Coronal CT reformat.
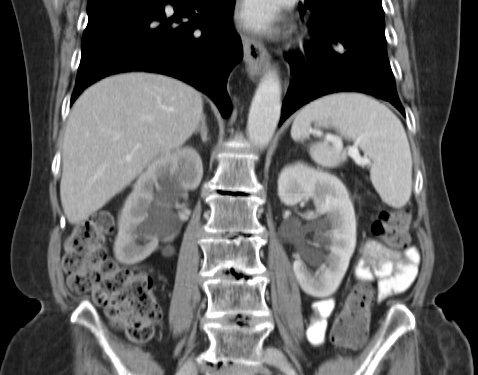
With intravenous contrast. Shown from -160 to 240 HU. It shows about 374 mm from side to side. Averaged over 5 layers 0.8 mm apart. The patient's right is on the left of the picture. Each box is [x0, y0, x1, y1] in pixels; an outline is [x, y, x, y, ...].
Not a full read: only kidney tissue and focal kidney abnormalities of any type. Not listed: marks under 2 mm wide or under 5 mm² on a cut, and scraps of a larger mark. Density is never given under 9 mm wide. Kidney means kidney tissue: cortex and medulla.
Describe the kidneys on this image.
Right kidney tissue: outline [185, 146, 191, 146, 196, 150, 201, 158, 203, 167, 202, 180, 192, 190, 184, 190, 176, 181, 170, 180, 168, 178, 167, 178, 162, 183, 155, 193, 149, 208, 147, 218, 142, 224, 142, 227, 139, 231, 139, 237, 137, 240, 139, 244, 141, 244, 145, 241, 144, 237, 146, 234, 156, 234, 158, 237, 157, 249, 138, 264, 133, 264, 129, 266, 121, 264, 116, 259, 114, 245, 117, 236, 120, 213, 124, 203, 139, 177, 154, 160, 167, 152, 174, 152]. Left kidney tissue: outline [296, 163, 303, 163, 311, 167, 320, 169, 336, 176, 341, 180, 349, 192, 351, 202, 354, 206, 355, 211, 356, 245, 355, 250, 350, 259, 349, 267, 337, 290, 332, 295, 327, 295, 320, 299, 314, 299, 310, 295, 307, 295, 301, 289, 296, 279, 293, 264, 295, 260, 303, 260, 306, 267, 312, 272, 319, 268, 326, 261, 326, 258, 330, 251, 330, 242, 328, 234, 331, 226, 327, 216, 317, 212, 312, 199, 306, 199, 292, 206, 287, 206, 281, 202, 278, 196, 279, 176, 282, 170, 288, 165, 293, 165].
No lesion is recorded in either kidney on this cut.